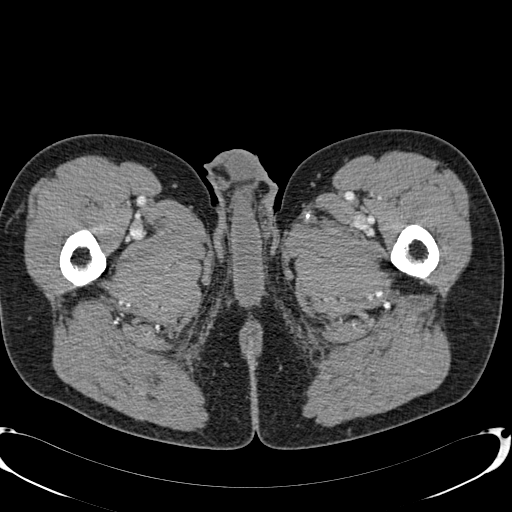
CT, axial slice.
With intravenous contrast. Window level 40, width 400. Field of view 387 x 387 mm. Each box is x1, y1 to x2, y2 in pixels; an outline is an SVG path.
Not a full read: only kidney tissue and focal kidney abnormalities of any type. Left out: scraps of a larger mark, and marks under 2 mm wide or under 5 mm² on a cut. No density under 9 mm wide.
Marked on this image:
The slice lies below the level of the kidney, by about 31 cm; no kidney tissue is cut.